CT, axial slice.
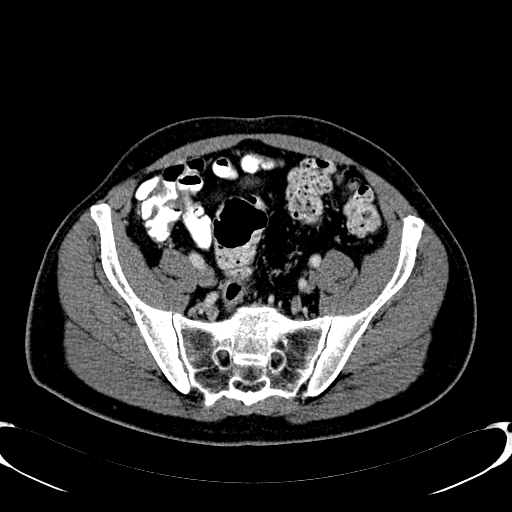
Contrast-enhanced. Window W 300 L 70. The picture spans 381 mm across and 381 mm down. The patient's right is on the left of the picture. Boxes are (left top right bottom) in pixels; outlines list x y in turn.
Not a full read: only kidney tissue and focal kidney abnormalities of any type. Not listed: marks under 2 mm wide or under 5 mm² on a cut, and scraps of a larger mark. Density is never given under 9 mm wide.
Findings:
No kidney is on this slice, which lies roughly 12 cm below the level of the kidneys.